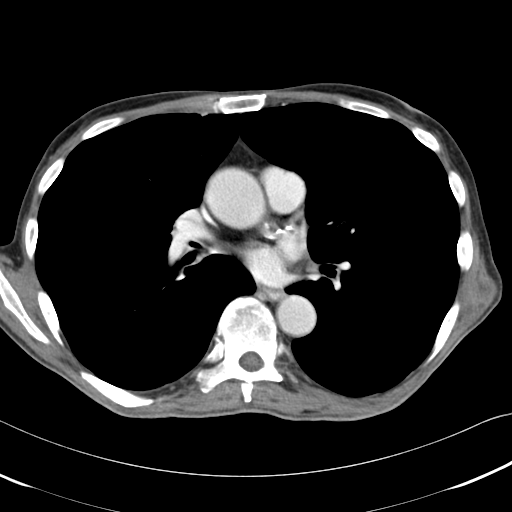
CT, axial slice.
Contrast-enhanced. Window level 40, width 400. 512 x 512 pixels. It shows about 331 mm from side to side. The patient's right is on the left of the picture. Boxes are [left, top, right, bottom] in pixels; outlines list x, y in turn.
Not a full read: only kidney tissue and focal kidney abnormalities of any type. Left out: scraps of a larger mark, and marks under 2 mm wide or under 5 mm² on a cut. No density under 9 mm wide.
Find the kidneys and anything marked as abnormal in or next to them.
The slice lies above the level of the kidneys, by about 10 cm; no kidney tissue is cut.